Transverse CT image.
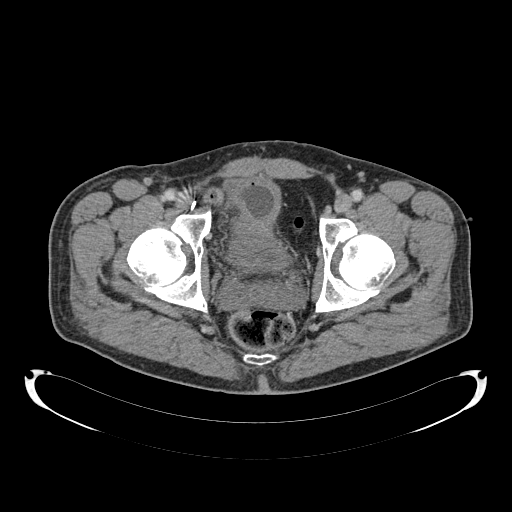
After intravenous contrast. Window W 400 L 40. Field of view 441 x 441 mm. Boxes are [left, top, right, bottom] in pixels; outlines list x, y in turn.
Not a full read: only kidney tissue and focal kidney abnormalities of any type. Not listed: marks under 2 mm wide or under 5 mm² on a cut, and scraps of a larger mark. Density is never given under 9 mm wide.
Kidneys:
This slice is roughly 15 cm below the level of the kidneys and shows no kidney.